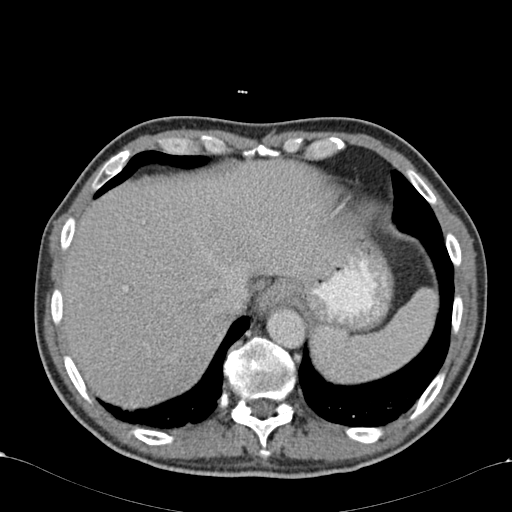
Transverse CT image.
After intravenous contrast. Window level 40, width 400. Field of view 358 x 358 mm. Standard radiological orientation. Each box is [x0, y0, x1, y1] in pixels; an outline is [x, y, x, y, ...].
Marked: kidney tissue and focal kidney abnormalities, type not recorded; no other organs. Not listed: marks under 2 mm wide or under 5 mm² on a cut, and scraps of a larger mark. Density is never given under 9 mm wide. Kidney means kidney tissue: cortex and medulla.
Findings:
No kidney is on this slice, which lies roughly 4 cm above the level of the kidney.